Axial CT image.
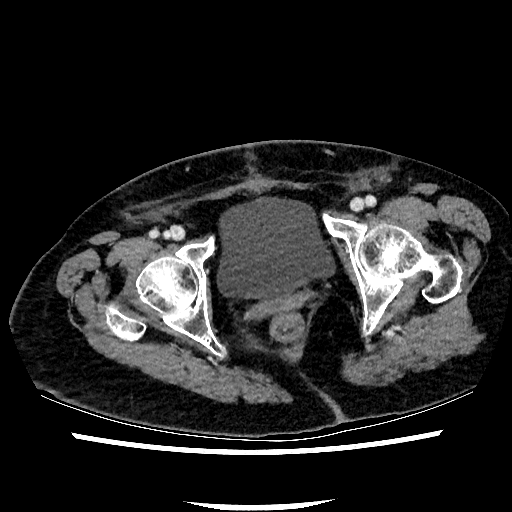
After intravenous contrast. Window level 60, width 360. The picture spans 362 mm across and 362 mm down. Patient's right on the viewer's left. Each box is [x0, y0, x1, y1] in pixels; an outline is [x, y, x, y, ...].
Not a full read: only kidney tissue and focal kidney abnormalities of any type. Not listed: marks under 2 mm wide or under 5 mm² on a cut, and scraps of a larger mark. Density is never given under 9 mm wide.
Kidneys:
The slice lies below the level of the kidneys, by about 16 cm; no kidney tissue is cut.